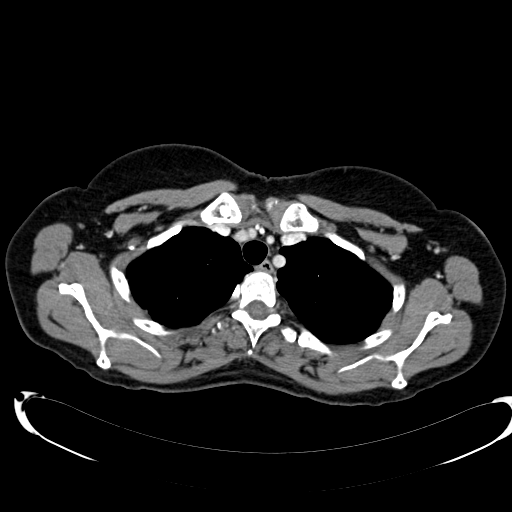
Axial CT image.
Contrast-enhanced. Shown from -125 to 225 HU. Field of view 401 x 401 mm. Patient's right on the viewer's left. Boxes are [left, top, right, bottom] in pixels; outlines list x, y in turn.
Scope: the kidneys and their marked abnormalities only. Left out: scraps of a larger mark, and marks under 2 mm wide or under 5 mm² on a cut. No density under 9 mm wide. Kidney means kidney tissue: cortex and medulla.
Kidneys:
This slice is about 24 cm above the level of the kidneys and shows no kidney.